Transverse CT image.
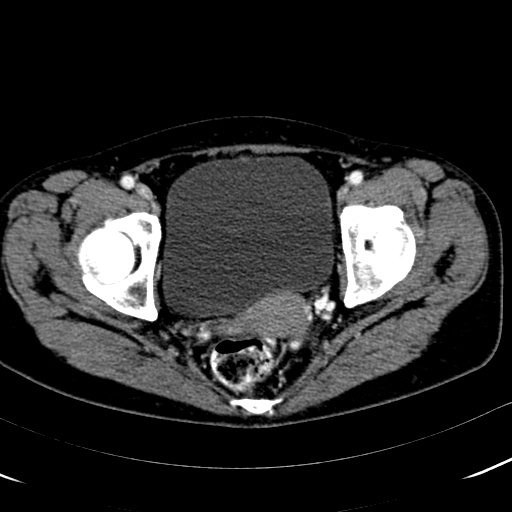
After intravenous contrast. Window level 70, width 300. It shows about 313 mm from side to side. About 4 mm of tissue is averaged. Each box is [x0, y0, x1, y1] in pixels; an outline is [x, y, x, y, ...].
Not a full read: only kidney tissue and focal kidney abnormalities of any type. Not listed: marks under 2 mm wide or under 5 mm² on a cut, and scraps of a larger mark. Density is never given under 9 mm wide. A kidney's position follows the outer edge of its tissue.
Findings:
The slice lies below the level of the kidneys, by roughly 15 cm; no kidney tissue is cut.